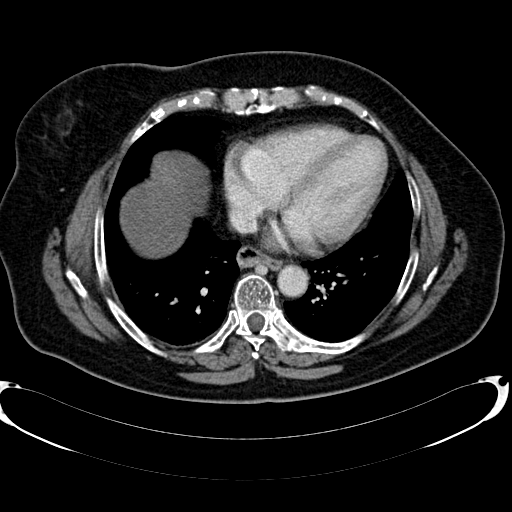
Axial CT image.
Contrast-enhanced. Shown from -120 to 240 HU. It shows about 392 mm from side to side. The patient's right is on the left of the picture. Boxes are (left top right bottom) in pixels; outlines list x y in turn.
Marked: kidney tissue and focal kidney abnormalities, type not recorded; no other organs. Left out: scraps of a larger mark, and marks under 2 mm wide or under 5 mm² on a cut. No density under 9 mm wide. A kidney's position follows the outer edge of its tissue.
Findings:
This slice is roughly 9 cm above the level of the kidneys and shows no kidney.